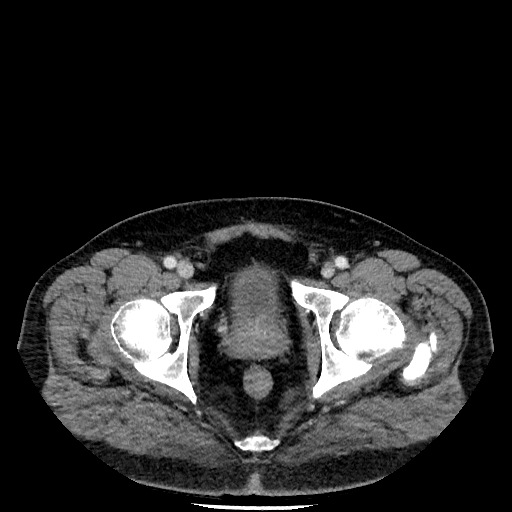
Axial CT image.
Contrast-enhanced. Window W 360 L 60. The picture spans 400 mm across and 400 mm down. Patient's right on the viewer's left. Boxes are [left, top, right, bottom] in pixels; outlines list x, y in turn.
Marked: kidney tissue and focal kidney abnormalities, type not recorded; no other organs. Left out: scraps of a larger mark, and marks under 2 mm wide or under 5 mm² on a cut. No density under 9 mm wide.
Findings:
No kidney is on this slice, which lies roughly 16 cm below the level of the kidney.